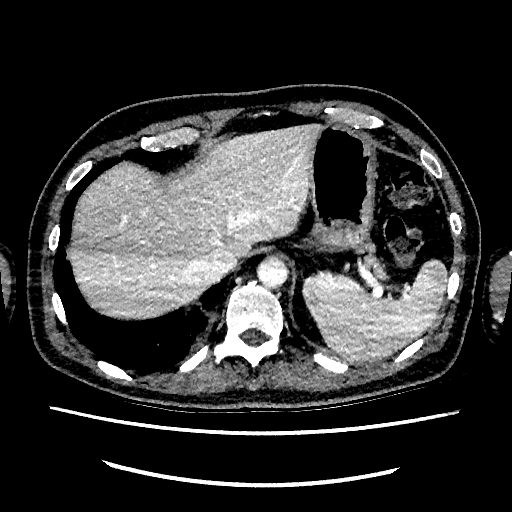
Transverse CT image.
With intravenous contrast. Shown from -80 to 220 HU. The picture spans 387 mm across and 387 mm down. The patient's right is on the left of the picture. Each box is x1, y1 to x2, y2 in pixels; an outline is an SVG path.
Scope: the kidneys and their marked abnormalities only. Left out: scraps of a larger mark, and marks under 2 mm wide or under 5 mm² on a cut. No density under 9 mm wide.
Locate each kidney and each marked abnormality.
No kidney is on this slice, which lies roughly 3 cm above the level of the kidney.